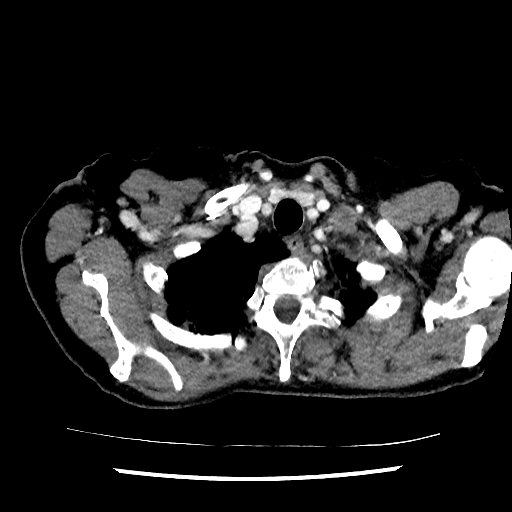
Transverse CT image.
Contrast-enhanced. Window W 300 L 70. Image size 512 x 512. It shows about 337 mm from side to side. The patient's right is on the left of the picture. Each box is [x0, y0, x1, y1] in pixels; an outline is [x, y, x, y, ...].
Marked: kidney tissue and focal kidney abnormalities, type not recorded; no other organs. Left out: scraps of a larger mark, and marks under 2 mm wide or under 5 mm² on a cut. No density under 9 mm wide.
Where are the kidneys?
The slice lies above the level of the kidneys, by roughly 26 cm; no kidney tissue is cut.
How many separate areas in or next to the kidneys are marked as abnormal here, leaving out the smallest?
None.